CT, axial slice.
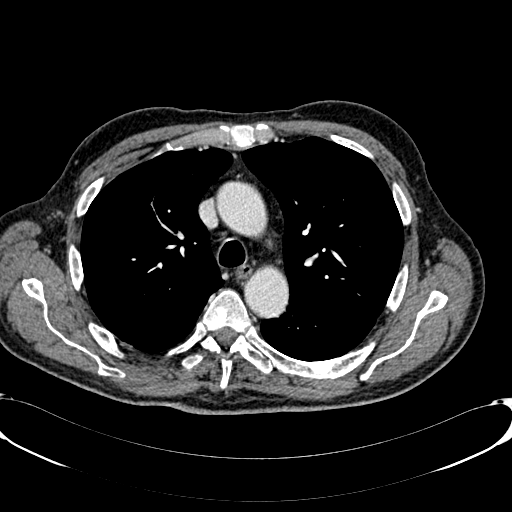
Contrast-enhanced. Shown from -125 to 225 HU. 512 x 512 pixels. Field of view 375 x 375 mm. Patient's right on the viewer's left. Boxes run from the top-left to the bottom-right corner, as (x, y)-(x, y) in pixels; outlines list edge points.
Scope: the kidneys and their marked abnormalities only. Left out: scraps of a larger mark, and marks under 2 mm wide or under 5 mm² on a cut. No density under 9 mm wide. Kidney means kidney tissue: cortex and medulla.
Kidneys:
The slice lies above the level of the kidneys, by about 19 cm; no kidney tissue is cut.